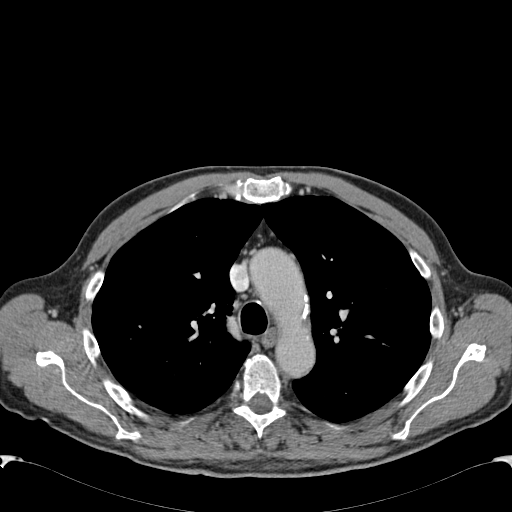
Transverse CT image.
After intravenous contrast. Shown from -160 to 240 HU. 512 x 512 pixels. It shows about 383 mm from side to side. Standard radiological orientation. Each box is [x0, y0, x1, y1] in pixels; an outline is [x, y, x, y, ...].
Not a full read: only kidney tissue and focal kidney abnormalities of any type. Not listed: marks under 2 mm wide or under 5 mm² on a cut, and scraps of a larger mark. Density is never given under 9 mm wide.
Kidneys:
The slice lies above the level of the kidneys, by roughly 18 cm; no kidney tissue is cut.